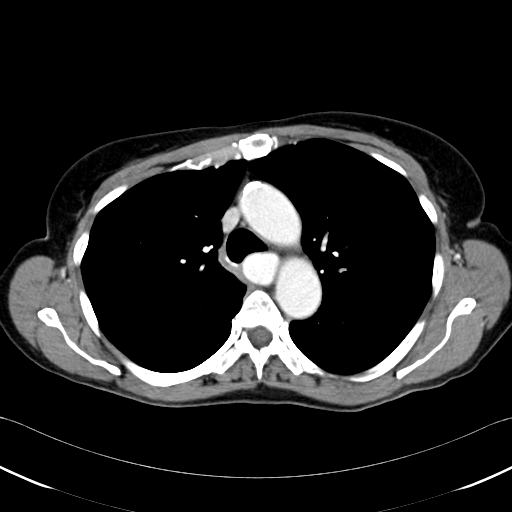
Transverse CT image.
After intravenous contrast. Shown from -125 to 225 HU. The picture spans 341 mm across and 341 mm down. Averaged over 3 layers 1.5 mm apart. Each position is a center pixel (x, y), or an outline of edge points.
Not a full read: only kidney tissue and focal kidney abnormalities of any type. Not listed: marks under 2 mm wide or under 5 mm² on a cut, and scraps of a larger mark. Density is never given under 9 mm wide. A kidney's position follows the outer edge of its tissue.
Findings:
The slice lies above the level of the kidneys, by about 15 cm; no kidney tissue is cut.